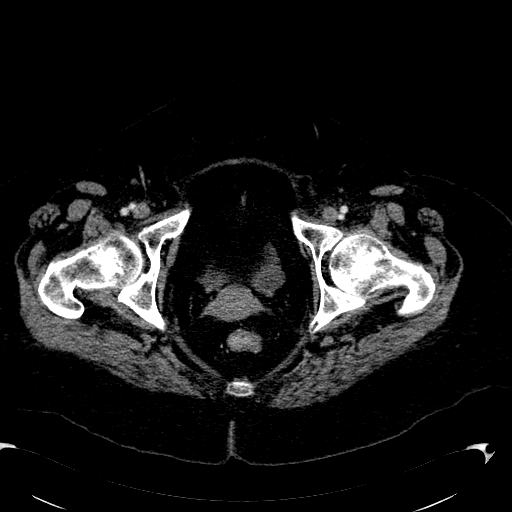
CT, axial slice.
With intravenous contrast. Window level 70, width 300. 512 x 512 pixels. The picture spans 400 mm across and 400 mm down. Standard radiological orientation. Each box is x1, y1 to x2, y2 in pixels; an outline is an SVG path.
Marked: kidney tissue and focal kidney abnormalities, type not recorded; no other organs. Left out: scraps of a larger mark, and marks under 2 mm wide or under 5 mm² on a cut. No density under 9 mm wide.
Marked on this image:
The slice lies below the level of the kidneys, by about 18 cm; no kidney tissue is cut.